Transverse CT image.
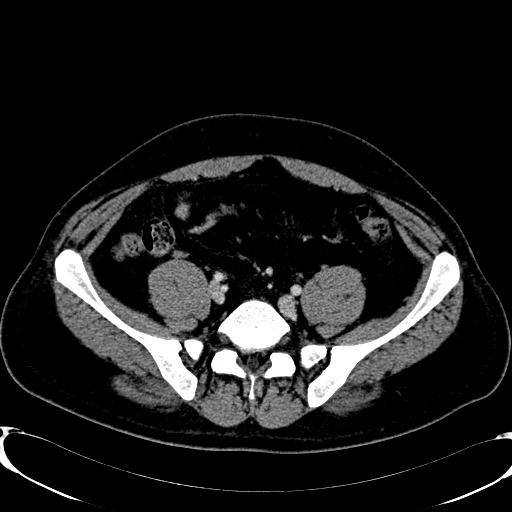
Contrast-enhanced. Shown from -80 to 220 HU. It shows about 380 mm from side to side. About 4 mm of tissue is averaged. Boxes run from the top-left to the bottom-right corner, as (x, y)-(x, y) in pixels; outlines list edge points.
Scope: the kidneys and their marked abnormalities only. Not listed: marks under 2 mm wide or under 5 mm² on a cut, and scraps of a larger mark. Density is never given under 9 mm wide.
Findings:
No kidney is on this slice, which lies about 11 cm below the level of the kidneys.